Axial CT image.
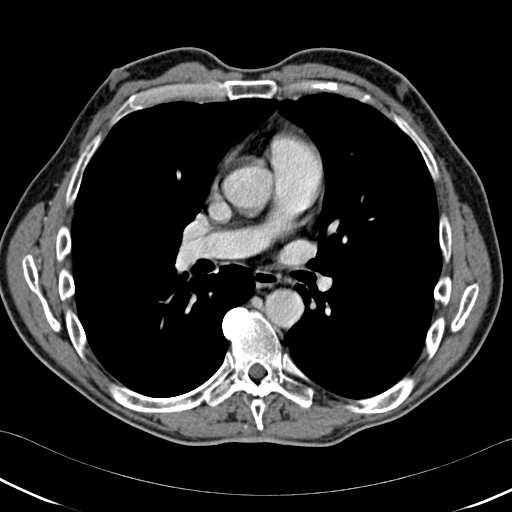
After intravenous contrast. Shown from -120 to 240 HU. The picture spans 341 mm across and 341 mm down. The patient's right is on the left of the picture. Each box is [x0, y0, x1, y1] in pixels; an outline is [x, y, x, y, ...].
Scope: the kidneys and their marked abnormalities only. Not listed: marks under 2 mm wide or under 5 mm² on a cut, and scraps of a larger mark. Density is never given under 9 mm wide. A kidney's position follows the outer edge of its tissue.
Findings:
This slice is about 12 cm above the level of the kidneys and shows no kidney.